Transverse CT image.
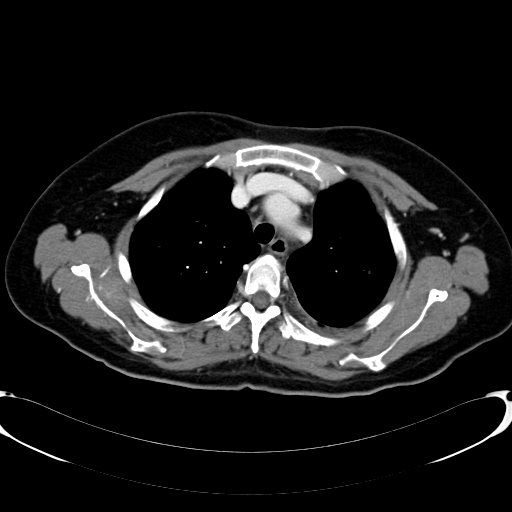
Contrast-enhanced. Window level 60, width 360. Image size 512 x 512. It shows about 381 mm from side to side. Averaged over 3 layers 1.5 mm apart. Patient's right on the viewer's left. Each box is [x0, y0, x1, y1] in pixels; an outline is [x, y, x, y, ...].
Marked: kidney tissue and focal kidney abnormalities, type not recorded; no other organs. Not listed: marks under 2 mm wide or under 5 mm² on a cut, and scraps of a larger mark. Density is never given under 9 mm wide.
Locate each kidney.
This slice is about 16 cm above the level of the kidneys and shows no kidney.
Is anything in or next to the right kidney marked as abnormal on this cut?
No.
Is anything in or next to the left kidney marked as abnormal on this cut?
No.